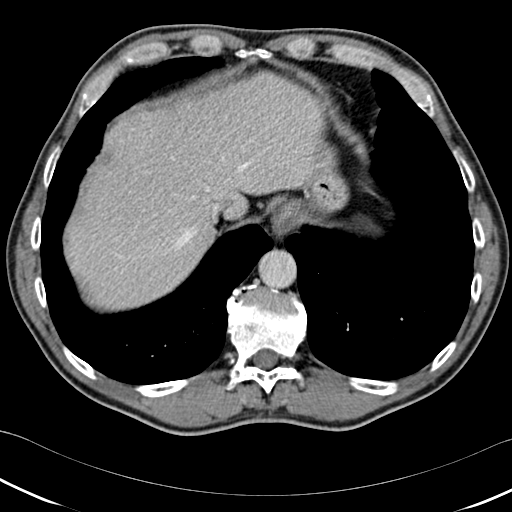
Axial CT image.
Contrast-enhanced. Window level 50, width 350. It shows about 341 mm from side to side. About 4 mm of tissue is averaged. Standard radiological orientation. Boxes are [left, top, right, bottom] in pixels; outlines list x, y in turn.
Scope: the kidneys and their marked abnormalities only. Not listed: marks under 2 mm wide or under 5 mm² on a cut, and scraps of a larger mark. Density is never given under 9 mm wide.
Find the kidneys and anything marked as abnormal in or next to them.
This slice is roughly 3 cm above the level of the kidneys and shows no kidney.